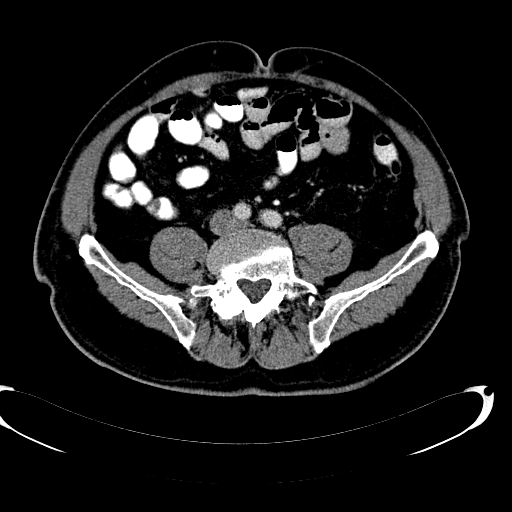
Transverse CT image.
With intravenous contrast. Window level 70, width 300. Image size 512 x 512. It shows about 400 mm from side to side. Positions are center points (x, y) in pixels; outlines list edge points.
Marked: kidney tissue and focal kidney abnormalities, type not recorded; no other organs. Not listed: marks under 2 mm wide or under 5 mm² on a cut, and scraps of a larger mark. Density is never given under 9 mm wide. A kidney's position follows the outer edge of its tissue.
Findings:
No kidney is on this slice, which lies roughly 4 cm below the level of the kidney.